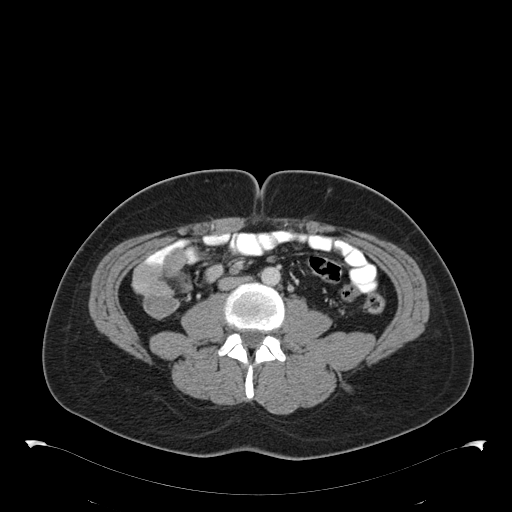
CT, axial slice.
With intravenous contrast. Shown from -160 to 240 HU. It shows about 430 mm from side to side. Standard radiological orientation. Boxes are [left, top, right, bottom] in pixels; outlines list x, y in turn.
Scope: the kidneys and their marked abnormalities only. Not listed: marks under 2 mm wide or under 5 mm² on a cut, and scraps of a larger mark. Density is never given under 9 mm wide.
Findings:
This slice is less than 3 cm below the level of the kidneys and shows no kidney.